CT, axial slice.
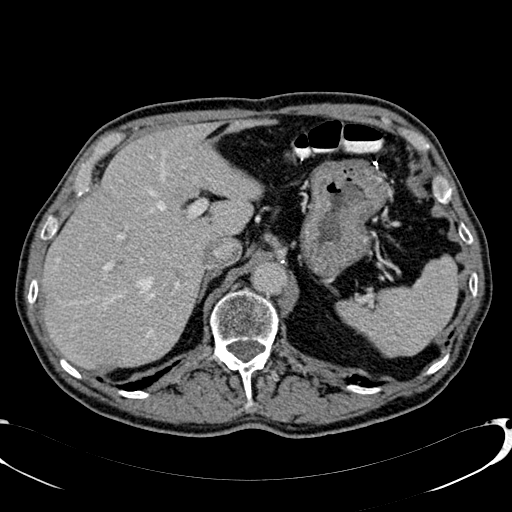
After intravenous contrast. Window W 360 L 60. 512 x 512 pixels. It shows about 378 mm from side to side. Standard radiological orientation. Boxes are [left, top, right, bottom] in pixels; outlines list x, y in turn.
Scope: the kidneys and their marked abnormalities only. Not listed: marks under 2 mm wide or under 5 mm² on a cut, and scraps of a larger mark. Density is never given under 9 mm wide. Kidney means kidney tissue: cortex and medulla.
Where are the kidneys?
This slice is less than 3 cm above the level of the kidneys and shows no kidney.
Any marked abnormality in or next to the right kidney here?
No.
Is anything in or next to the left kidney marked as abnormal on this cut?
No.